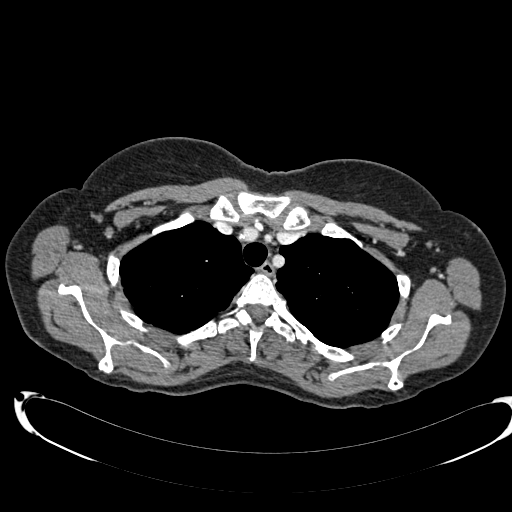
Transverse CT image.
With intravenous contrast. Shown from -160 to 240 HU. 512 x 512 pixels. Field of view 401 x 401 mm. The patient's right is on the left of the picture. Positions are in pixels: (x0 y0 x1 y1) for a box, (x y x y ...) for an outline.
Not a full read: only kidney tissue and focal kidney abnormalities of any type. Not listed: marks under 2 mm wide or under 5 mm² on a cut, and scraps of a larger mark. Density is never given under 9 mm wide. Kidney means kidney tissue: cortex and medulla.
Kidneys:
The slice lies above the level of the kidneys, by about 24 cm; no kidney tissue is cut.